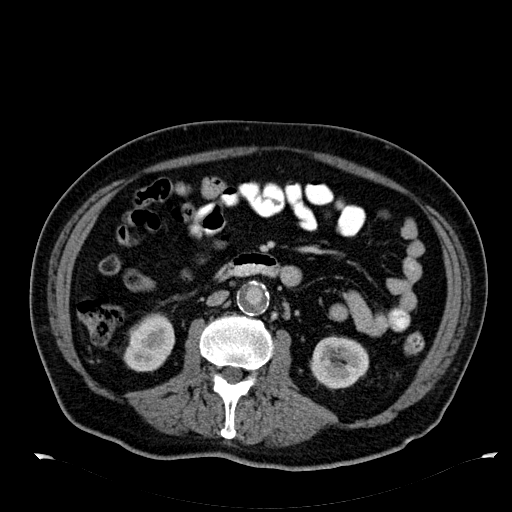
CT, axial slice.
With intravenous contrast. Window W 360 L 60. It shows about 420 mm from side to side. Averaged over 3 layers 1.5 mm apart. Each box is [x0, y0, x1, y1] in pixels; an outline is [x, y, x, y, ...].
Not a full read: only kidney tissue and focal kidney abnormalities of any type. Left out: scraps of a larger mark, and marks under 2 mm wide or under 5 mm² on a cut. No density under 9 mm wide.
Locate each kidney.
Right kidney tissue: outline [154, 313, 161, 313, 162, 315, 166, 316, 168, 320, 171, 322, 174, 330, 174, 344, 171, 354, 167, 357, 165, 362, 160, 367, 151, 372, 138, 372, 130, 368, 126, 361, 124, 360, 124, 355, 126, 354, 126, 350, 129, 344, 129, 333, 135, 325, 137, 325, 144, 318, 153, 315], at the level of its lower pole. Left kidney tissue: outline [329, 336, 338, 336, 339, 338, 355, 340, 367, 351, 369, 357, 369, 368, 367, 373, 359, 378, 355, 384, 348, 386, 347, 388, 329, 388, 328, 386, 319, 382, 312, 372, 311, 361, 313, 351, 315, 350, 319, 341, 328, 338], at the level of its lower pole.
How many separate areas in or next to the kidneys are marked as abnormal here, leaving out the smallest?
None to list on this cut.
The right kidney shows no marked focal abnormality here.